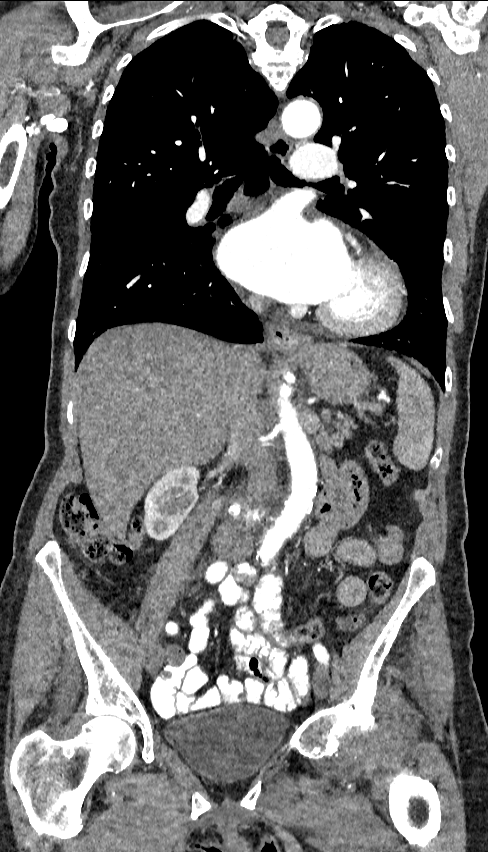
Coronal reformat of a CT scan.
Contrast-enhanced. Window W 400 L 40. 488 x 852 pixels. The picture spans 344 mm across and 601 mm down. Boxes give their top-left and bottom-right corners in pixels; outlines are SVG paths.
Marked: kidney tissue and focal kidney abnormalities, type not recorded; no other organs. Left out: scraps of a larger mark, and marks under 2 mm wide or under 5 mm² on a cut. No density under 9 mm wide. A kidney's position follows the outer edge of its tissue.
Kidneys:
Right kidney tissue: x1=143 y1=465 x2=201 y2=542. The left kidney is not seen on this cut.
No focal abnormality is marked in the right kidney on this image.